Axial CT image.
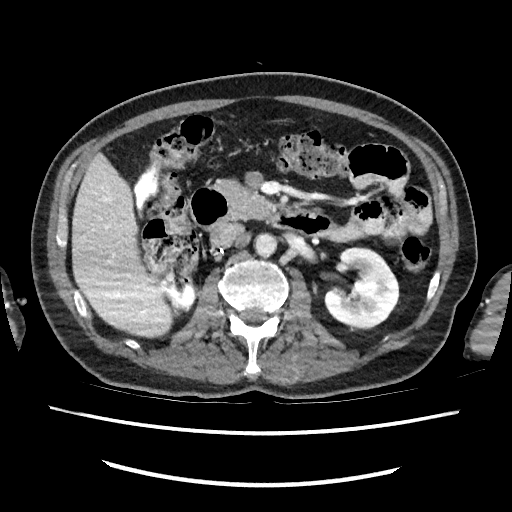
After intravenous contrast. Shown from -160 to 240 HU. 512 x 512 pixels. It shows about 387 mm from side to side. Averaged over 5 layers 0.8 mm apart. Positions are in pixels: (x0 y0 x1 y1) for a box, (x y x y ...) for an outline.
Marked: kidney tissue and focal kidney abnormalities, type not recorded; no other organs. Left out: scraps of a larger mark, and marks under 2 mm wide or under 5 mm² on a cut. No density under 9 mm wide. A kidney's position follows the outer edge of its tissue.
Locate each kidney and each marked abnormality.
The right renal fossa holds no kidney. Left kidney (322 245 401 330), cut through its mid portion.
No lesion is recorded in the left kidney on this cut.